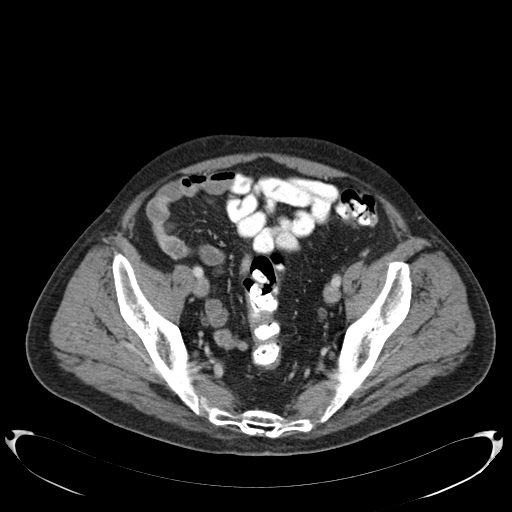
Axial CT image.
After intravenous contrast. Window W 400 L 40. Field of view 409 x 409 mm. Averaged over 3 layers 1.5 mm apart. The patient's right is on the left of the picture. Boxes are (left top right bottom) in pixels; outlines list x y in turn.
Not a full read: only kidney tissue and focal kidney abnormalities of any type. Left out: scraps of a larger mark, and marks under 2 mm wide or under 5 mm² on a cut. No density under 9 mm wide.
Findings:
The slice lies below the level of the kidneys, by about 12 cm; no kidney tissue is cut.